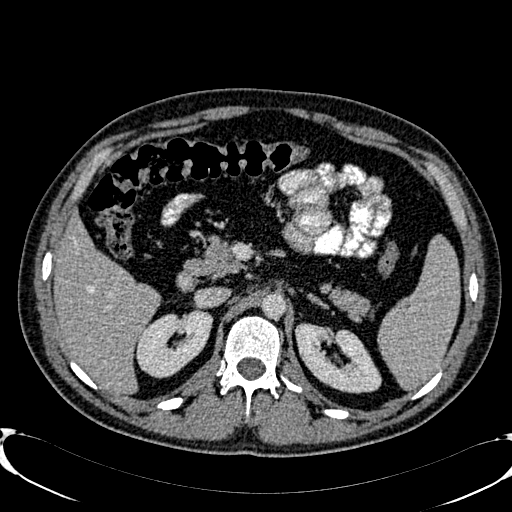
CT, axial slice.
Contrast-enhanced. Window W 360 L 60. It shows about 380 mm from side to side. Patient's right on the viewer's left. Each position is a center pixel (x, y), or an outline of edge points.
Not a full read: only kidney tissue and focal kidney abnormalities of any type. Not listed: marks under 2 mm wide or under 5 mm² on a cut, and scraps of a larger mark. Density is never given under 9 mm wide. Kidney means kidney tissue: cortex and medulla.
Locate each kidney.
Right kidney tissue: outline (193, 312) (205, 312) (210, 314) (213, 318) (213, 324) (205, 346) (203, 347) (201, 352) (170, 377) (151, 377) (152, 376) (149, 373) (141, 368) (139, 363) (138, 348) (141, 335) (152, 323) (158, 319) (167, 315) (175, 315) (183, 320) (182, 328) (180, 332) (174, 334) (167, 342) (167, 346) (172, 349) (176, 349) (188, 337) (186, 324) (190, 317) (189, 315). Left kidney tissue: outline (302, 324) (315, 325) (324, 328) (327, 331) (328, 338) (321, 344) (321, 347) (330, 361) (337, 367) (341, 368) (350, 366) (352, 364) (336, 343) (334, 336) (339, 331) (342, 330) (353, 333) (365, 347) (380, 375) (380, 386) (375, 391) (371, 392) (349, 393) (331, 387) (321, 381) (313, 374) (305, 364) (299, 353) (295, 332) (297, 326) (299, 327).
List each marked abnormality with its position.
No lesion is recorded in the right kidney on this cut.